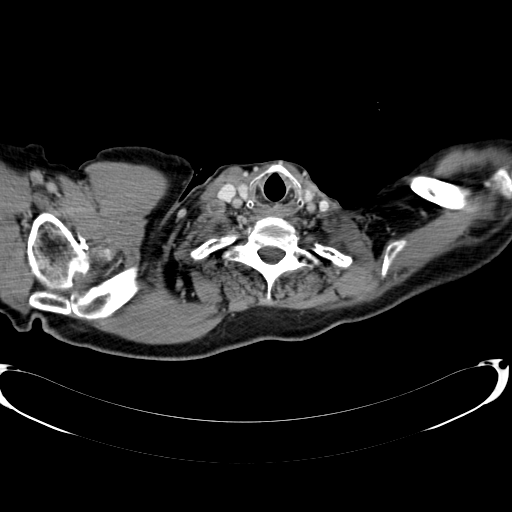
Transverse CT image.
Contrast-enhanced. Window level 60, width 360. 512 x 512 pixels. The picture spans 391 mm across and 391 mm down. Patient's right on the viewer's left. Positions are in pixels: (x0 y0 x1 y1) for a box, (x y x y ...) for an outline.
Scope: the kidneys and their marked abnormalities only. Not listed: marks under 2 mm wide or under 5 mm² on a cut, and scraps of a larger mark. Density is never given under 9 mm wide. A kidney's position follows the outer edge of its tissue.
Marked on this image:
The slice lies above the level of the kidneys, by about 31 cm; no kidney tissue is cut.